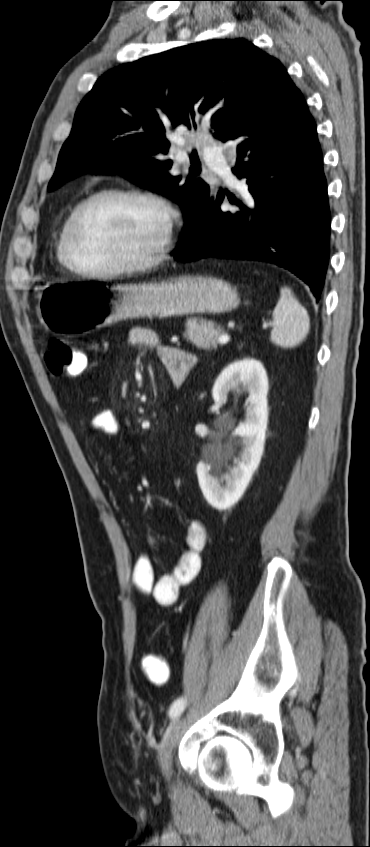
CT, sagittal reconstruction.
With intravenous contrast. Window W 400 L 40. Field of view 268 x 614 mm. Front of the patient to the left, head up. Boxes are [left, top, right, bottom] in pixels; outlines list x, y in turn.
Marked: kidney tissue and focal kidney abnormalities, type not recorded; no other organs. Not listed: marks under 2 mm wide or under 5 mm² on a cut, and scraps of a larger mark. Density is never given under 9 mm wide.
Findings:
Left kidney tissue: [195, 356, 270, 513].
The left kidney shows no marked focal abnormality here.